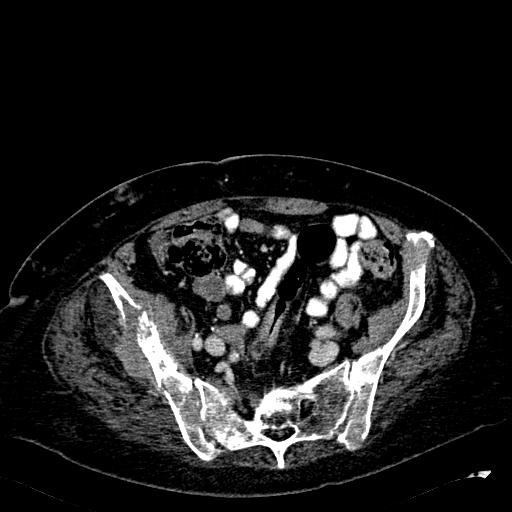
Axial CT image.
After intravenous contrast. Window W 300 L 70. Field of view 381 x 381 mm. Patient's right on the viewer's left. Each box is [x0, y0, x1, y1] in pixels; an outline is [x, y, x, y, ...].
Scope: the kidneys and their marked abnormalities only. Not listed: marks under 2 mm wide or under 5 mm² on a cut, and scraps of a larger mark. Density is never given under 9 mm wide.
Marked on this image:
No kidney is on this slice, which lies about 7 cm below the level of the kidneys.